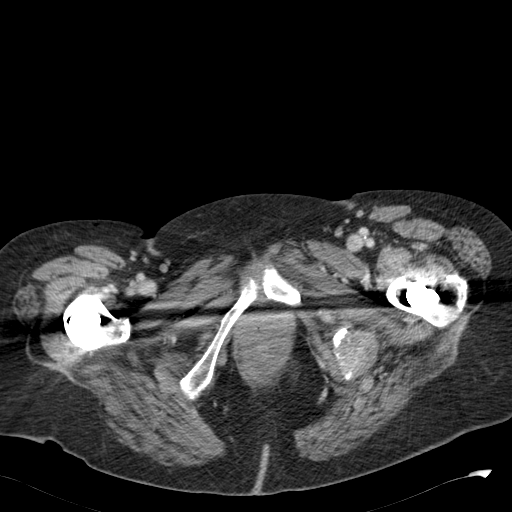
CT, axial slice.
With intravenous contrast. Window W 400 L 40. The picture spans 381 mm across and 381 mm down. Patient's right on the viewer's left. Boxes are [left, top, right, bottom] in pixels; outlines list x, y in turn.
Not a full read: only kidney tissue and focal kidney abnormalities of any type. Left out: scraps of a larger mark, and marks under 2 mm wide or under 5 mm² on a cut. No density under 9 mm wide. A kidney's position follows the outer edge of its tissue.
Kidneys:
This slice is roughly 18 cm below the level of the kidneys and shows no kidney.